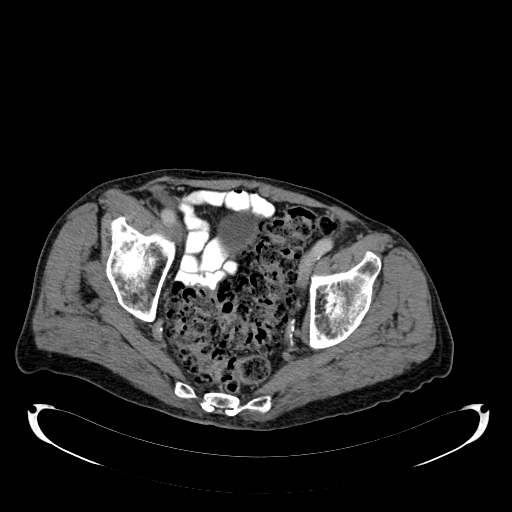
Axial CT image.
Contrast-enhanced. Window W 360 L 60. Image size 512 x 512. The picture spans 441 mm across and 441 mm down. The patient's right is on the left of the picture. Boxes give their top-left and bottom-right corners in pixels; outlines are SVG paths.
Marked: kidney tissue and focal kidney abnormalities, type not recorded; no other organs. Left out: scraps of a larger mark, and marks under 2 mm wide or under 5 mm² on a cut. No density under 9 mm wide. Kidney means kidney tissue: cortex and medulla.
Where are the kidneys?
The slice lies below the level of the kidneys, by roughly 9 cm; no kidney tissue is cut.
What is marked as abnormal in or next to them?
None.